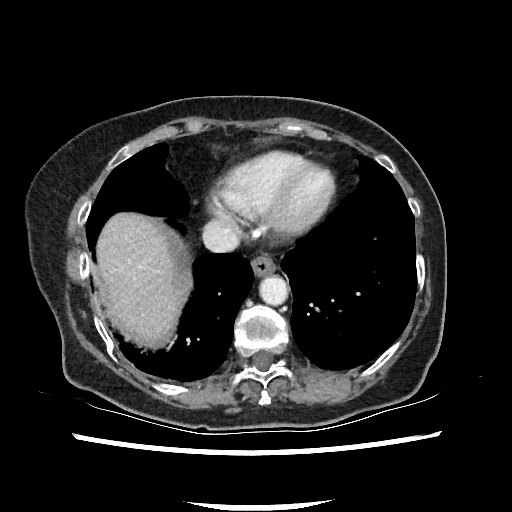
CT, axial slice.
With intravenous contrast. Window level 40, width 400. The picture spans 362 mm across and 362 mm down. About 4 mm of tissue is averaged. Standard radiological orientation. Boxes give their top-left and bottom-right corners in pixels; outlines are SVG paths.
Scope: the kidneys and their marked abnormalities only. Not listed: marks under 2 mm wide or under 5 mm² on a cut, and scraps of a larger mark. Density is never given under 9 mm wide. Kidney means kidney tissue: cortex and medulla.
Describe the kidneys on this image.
The slice lies above the level of the kidneys, by roughly 6 cm; no kidney tissue is cut.